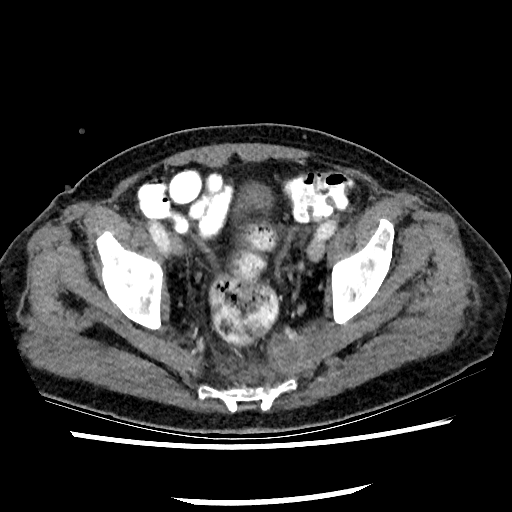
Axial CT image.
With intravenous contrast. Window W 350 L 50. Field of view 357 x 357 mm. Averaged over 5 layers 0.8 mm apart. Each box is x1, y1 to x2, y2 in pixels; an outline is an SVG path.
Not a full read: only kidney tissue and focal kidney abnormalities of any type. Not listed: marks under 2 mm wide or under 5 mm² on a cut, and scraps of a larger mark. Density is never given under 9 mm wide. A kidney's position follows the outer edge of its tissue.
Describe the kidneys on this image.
This slice is about 8 cm below the level of the kidneys and shows no kidney.